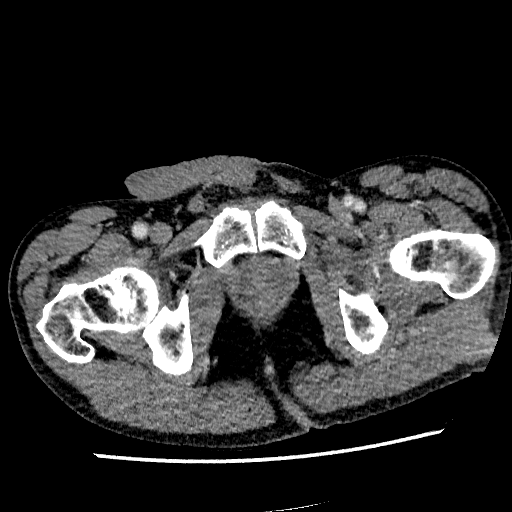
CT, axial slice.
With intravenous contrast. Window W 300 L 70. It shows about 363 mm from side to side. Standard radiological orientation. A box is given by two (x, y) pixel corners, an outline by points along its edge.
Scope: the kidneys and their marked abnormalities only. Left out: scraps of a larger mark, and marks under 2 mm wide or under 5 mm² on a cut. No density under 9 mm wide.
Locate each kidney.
The slice lies below the level of the kidneys, by roughly 17 cm; no kidney tissue is cut.
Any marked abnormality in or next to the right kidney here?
No.
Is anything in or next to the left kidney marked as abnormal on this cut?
No.